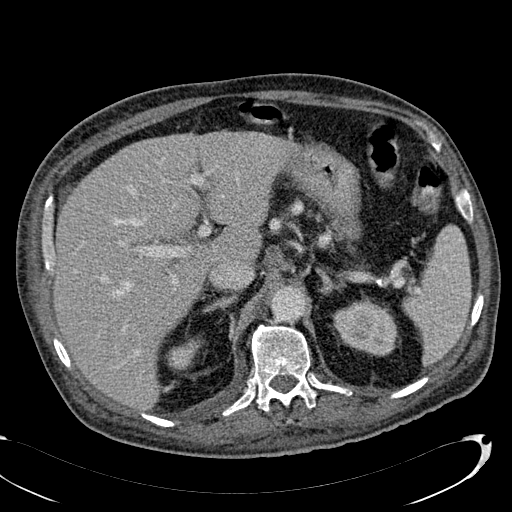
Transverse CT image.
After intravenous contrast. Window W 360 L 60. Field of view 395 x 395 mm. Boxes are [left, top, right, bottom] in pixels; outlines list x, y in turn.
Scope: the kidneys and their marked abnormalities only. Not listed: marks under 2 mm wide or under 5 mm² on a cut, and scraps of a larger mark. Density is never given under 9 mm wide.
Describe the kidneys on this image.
Right kidney tissue: outline [191, 338, 201, 338, 202, 343, 200, 349, 198, 350, 196, 355, 194, 356, 194, 358, 192, 360, 191, 366, 189, 366, 185, 369, 181, 369, 180, 371, 176, 371, 175, 369, 170, 368, 169, 365, 167, 364, 167, 355, 169, 354, 170, 351, 174, 347, 178, 347, 183, 345, 184, 343, 186, 343]. Left kidney tissue: outline [362, 301, 368, 301, 373, 303, 374, 305, 386, 308, 389, 313, 393, 316, 395, 326, 397, 327, 397, 340, 395, 341, 394, 350, 388, 355, 372, 355, 366, 353, 365, 351, 354, 349, 342, 340, 340, 333, 334, 327, 334, 312, 341, 310, 342, 308, 348, 307, 355, 302], cut through its upper third.
No abnormality is recorded in either kidney on this cut.